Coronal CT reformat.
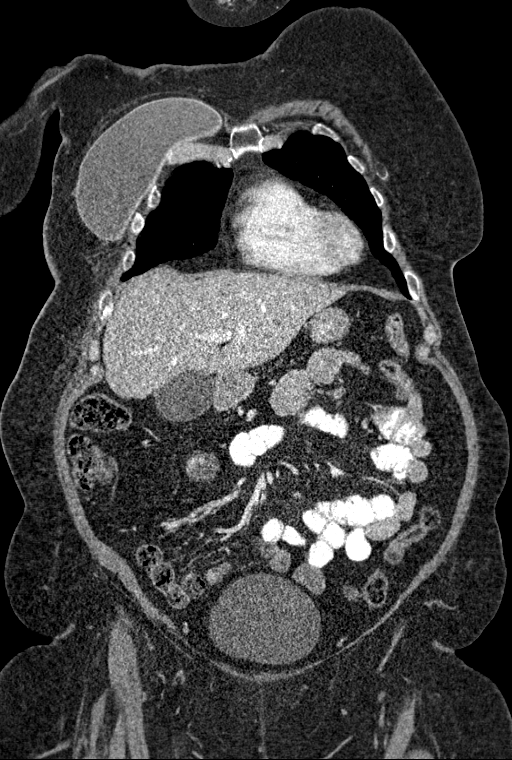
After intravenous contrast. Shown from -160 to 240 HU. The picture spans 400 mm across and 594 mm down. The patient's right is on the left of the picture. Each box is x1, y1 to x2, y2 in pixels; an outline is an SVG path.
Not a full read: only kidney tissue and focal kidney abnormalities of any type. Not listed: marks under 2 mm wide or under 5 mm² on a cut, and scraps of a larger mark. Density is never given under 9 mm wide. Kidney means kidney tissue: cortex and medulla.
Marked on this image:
Right kidney tissue: outline M203 453H210L217 457V461L219 463V469L216 477L208 479L215 465L211 462L200 461L193 468V471L191 475L193 479L189 478L187 475V464L188 462L196 454H202Z. No left kidney on this image.
The right kidney has an abnormality of 21 by 15 mm, at x1=190 y1=459 x2=216 y2=480; average density 10 HU, hypodense to the adjacent parenchyma (35 HU).